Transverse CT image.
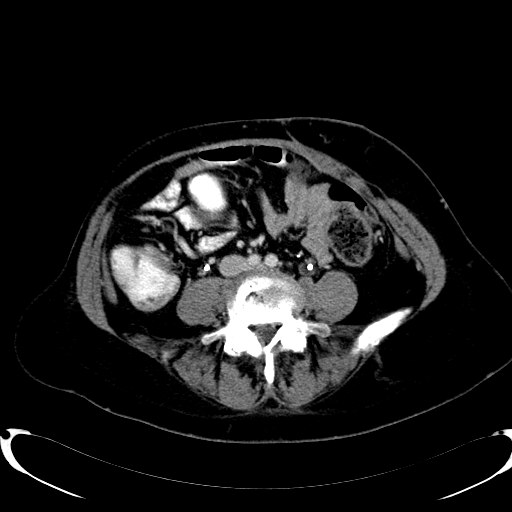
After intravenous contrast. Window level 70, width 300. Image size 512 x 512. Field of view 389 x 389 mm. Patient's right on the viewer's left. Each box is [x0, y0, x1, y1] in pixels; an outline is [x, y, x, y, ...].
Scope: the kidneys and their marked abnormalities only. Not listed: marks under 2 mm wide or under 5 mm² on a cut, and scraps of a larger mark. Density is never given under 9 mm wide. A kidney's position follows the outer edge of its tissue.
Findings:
The slice lies below the level of the kidneys, by about 4 cm; no kidney tissue is cut.